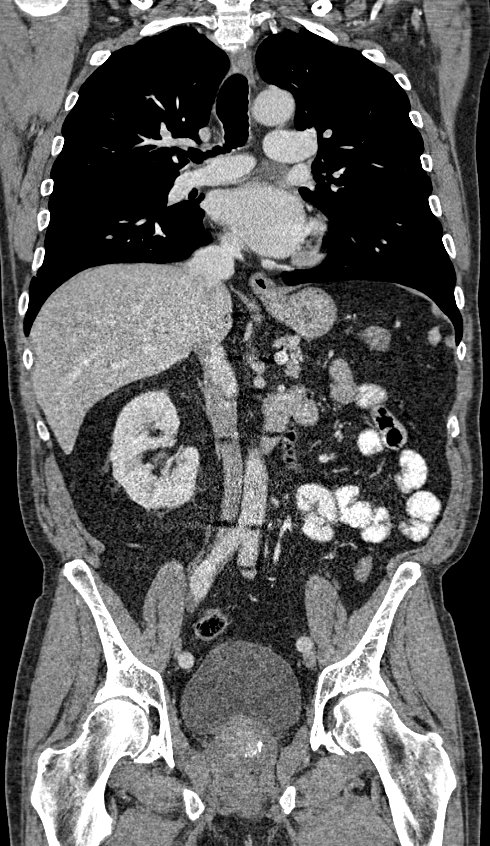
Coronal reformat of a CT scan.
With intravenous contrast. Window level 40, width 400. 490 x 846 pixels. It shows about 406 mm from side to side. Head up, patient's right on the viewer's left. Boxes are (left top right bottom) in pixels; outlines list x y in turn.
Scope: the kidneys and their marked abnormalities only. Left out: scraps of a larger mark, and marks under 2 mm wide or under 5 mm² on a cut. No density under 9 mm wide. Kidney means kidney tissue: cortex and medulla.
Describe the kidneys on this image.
Right kidney tissue: outline (152 391 162 392 168 398 171 404 175 407 179 426 172 437 175 440 174 445 160 447 158 449 145 450 142 454 139 454 146 456 148 458 151 465 151 472 170 473 175 463 175 459 180 455 182 451 189 446 195 448 199 456 198 469 192 493 184 504 171 509 144 507 136 503 113 473 113 464 109 455 112 451 115 429 122 411 130 402 139 396). There is no left kidney.
No focal abnormality is recorded in the right kidney on this cut.